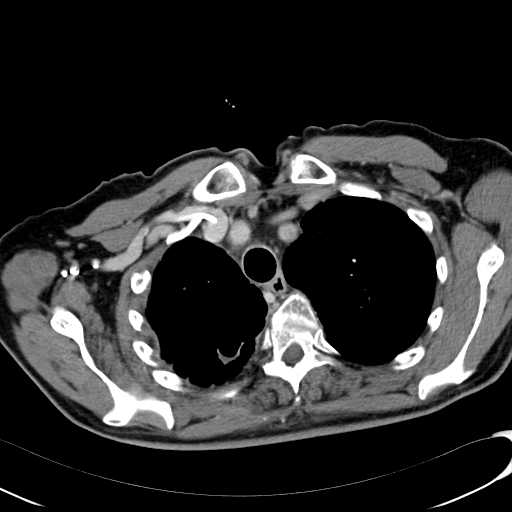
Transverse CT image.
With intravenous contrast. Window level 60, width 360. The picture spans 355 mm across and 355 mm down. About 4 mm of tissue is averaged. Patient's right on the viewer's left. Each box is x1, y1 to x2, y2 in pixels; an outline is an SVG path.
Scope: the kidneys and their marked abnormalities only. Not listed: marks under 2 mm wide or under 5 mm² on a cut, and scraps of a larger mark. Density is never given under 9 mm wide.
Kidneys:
No kidney is on this slice, which lies about 21 cm above the level of the kidneys.